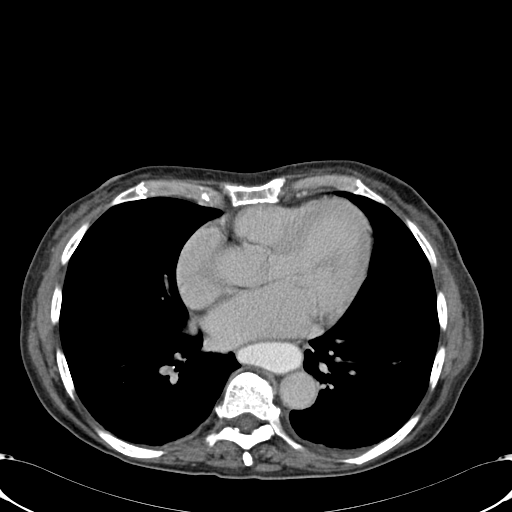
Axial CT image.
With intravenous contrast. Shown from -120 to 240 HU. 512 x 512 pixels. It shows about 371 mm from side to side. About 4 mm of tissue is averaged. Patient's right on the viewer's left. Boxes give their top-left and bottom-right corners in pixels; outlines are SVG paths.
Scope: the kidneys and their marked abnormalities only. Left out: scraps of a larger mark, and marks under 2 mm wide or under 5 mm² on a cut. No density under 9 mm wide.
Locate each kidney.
This slice is roughly 14 cm above the level of the kidneys and shows no kidney.
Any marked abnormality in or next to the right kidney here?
No.
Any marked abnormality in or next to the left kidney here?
No.